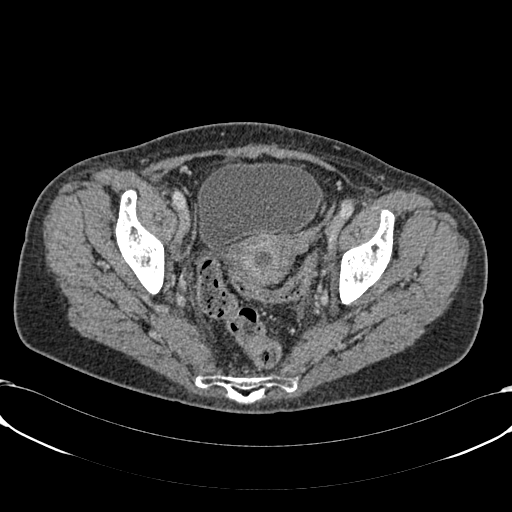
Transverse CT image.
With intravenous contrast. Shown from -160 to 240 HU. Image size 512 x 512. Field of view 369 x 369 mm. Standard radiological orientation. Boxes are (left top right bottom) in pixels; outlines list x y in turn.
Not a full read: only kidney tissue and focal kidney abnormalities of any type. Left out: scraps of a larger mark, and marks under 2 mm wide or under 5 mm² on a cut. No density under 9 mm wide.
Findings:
No kidney is on this slice, which lies about 12 cm below the level of the kidneys.